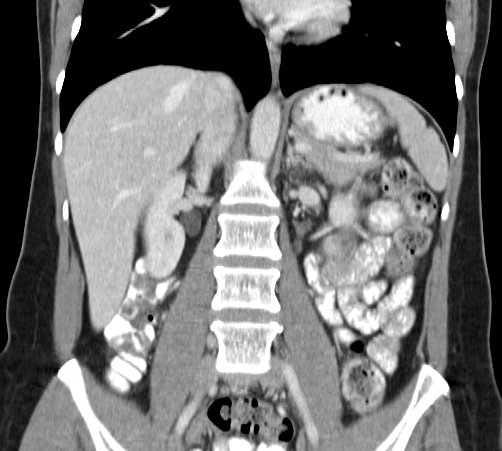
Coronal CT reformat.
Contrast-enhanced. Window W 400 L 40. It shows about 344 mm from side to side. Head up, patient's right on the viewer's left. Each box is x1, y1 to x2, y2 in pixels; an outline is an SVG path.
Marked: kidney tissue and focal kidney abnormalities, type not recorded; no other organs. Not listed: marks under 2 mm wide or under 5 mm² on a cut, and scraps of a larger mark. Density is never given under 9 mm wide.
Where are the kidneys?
Right kidney tissue: in two parts, outline M179 171H183L186 174L185 190L183 193V198L176 202L183 203L188 207L177 213L174 217L182 225L185 235V245L180 256L179 262L174 271L165 278L154 279L144 267L145 256L147 252L144 235L147 209L156 190L171 175Z and outline M199 168H207L209 172L208 185L204 191H199L196 185V171Z. Left kidney tissue: in two parts, outline M333 239L339 242L341 249V253L338 256L341 261V267L338 271H330L327 268V265L325 262L326 244L327 241Z and outline M340 191L346 195L355 199L358 205V221L351 232H344L330 217L331 203Z.
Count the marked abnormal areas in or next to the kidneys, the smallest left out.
None.
No abnormality is recorded in either kidney on this cut.